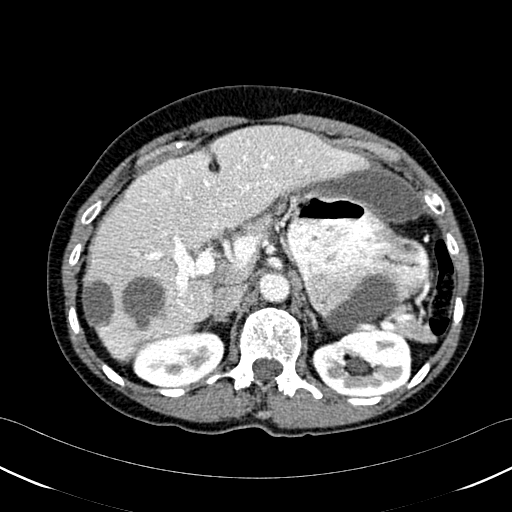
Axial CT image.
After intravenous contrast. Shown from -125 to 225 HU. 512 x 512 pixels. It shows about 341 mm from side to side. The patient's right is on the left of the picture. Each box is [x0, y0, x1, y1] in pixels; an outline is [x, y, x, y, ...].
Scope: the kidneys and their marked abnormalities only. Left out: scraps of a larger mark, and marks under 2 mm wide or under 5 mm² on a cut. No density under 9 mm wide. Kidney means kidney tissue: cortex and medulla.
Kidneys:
Right kidney tissue: outline [201, 333, 209, 333, 216, 337, 219, 341, 221, 339, 224, 345, 224, 352, 221, 360, 214, 368, 200, 379, 194, 381, 191, 384, 183, 386, 161, 387, 152, 384, 147, 380, 144, 380, 136, 374, 134, 368, 135, 359, 146, 346, 157, 342, 173, 341], at the level of its upper pole. Left kidney tissue: outline [352, 332, 383, 332, 403, 339, 410, 351, 411, 368, 410, 375, 407, 381, 393, 390, 380, 395, 370, 396, 345, 395, 339, 393, 339, 391, 329, 386, 322, 379, 315, 365, 315, 354, 323, 348, 340, 344, 344, 337].
No lesion is recorded in either kidney on this cut.